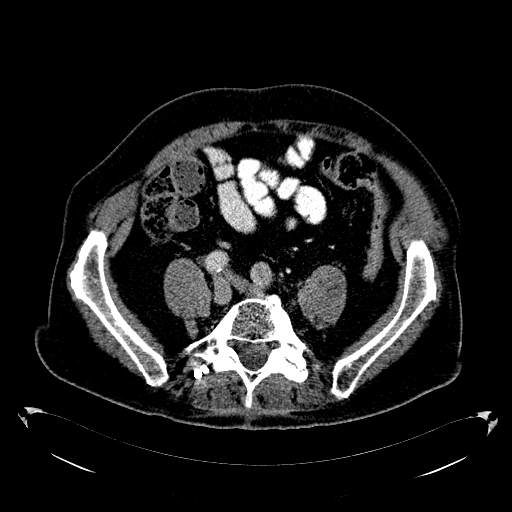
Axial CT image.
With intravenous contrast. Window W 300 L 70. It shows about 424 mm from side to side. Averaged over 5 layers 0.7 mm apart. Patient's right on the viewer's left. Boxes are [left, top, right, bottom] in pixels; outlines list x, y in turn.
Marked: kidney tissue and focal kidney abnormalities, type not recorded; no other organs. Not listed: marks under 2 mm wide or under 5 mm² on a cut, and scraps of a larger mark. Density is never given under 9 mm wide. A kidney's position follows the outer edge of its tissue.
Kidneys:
This slice is roughly 5 cm below the level of the kidney and shows no kidney.